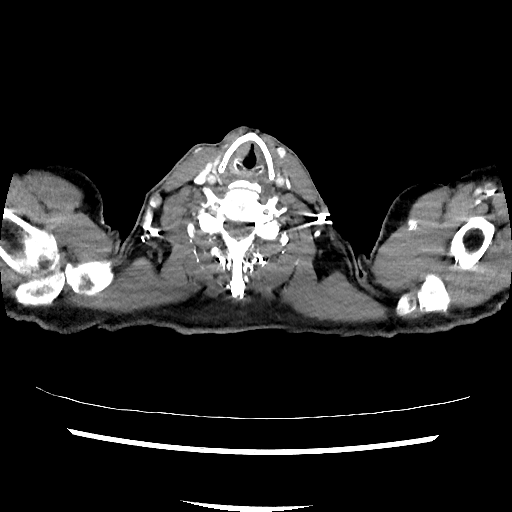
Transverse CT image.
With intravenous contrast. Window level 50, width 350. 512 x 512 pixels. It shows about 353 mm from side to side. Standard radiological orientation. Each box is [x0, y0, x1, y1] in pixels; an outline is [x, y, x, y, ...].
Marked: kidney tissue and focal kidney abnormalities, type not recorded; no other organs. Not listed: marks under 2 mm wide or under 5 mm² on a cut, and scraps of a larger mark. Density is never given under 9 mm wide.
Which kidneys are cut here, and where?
The slice lies above the level of the kidneys, by roughly 27 cm; no kidney tissue is cut.
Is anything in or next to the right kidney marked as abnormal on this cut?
No.
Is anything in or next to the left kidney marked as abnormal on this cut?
No.